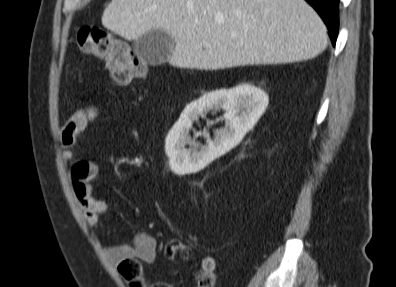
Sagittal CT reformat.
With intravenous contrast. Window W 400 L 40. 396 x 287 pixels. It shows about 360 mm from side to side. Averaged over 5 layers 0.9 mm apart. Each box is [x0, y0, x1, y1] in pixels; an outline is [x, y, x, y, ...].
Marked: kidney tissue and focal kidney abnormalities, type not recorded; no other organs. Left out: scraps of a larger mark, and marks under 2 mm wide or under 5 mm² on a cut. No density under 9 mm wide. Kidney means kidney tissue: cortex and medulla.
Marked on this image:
Right kidney tissue: outline [243, 82, 254, 83, 257, 87, 267, 93, 269, 103, 267, 109, 260, 120, 253, 126, 251, 131, 236, 147, 215, 160, 206, 168, 197, 173, 189, 173, 187, 175, 177, 176, 173, 173, 170, 168, 169, 158, 165, 149, 165, 139, 168, 131, 176, 123, 184, 107, 207, 92, 216, 89, 230, 89].